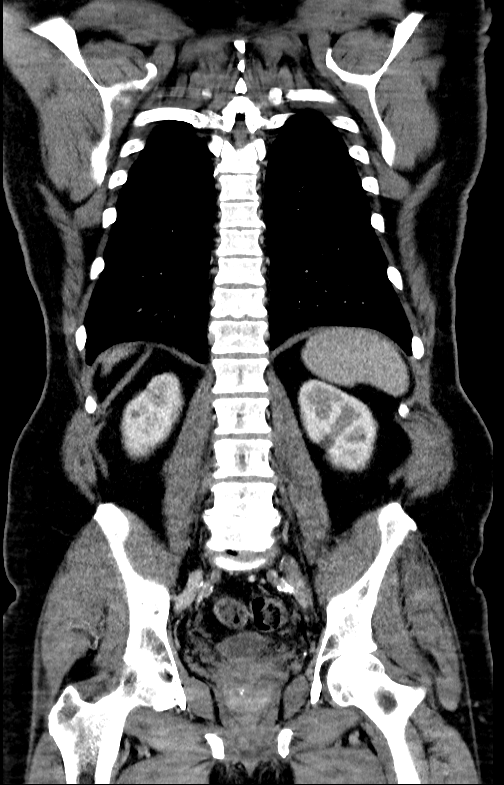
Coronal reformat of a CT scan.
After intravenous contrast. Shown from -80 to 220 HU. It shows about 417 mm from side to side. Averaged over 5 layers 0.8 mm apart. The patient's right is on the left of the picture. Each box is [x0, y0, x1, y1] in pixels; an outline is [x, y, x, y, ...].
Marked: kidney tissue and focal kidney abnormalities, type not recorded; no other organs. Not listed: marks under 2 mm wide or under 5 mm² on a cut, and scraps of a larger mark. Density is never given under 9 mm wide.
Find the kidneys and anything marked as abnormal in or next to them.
Right kidney tissue: [121, 371, 184, 456]. Left kidney tissue: outline [310, 379, 326, 382, 337, 387, 349, 395, 358, 398, 371, 411, 373, 418, 377, 423, 377, 438, 374, 443, 374, 450, 371, 460, 364, 469, 350, 470, 336, 466, 332, 463, 327, 451, 332, 442, 330, 438, 326, 437, 320, 443, 310, 438, 304, 426, 301, 407, 299, 403, 300, 392, 303, 384].
| Finding and side | Description | Size on this cut | Attenuation | Position |
|---|---|---|---|---|
| focal abnormality, right kidney | lateral part | 0.6 x 0.6 cm | - | [131, 410, 140, 418] |
| focal abnormality, left kidney | seen only at its margin on this cut | - | - | [319, 435, 333, 450] |